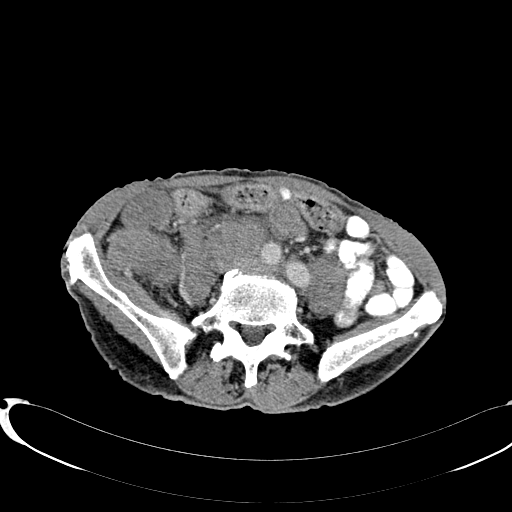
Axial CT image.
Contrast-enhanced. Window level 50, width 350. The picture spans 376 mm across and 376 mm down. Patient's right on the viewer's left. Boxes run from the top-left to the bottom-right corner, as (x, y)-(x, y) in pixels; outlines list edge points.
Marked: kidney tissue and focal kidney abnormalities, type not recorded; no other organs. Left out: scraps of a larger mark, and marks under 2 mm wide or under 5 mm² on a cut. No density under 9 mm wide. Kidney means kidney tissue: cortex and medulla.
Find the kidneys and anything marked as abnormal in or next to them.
This slice is about 6 cm below the level of the kidneys and shows no kidney.